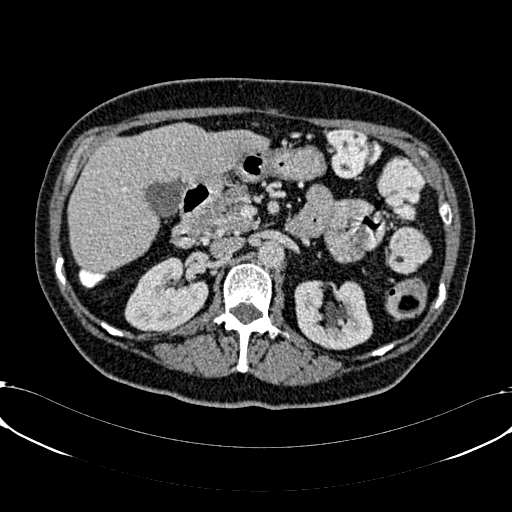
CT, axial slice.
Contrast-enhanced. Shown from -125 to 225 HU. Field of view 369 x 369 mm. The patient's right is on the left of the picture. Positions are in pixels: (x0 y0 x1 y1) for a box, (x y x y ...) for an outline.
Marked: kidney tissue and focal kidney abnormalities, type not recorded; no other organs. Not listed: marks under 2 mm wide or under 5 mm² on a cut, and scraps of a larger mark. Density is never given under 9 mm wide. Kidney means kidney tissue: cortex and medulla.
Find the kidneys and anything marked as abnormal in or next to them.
Right kidney tissue: (123 257 211 334), cut through its mid portion. Left kidney tissue: (292 279 375 352).
No focal abnormality is marked in either kidney on this image.